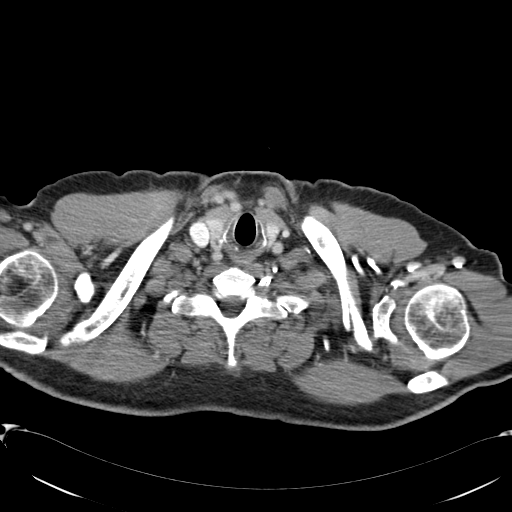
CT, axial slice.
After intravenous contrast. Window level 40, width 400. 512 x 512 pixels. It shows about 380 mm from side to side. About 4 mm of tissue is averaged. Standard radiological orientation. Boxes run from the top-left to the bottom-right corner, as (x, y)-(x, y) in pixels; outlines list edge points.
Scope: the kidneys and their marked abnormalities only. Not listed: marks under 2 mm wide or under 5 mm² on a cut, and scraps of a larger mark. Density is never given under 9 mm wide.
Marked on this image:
No kidney is on this slice, which lies roughly 29 cm above the level of the kidney.